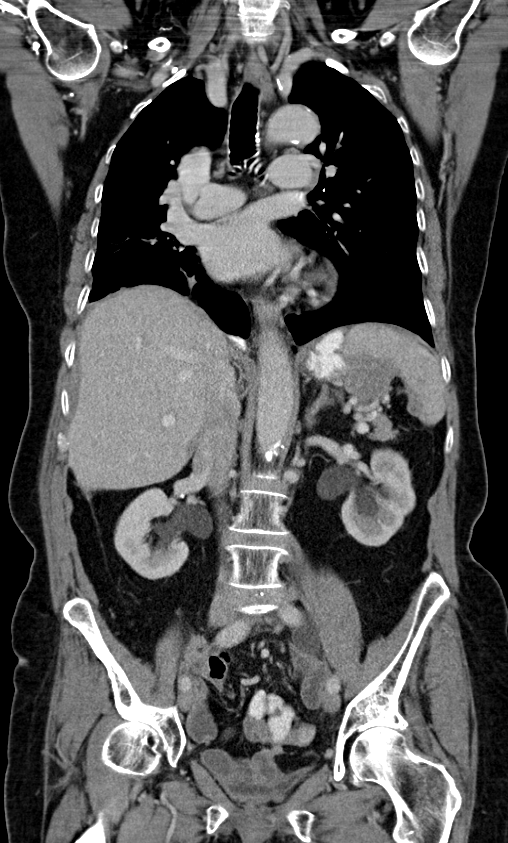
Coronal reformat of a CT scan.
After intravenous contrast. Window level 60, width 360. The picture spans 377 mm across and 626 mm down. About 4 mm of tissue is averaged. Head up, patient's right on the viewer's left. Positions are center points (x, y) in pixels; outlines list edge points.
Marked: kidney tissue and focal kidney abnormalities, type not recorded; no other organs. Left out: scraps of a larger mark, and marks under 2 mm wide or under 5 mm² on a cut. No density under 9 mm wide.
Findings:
Right kidney tissue: outline (152, 488) (157, 488) (163, 491) (167, 496) (167, 512) (162, 517) (155, 518) (148, 525) (146, 532) (146, 541) (150, 548) (159, 551) (164, 550) (166, 546) (175, 543) (184, 542) (188, 545) (188, 554) (182, 567) (176, 573) (159, 579) (148, 579) (139, 574) (123, 559) (117, 550) (115, 543) (115, 530) (119, 520) (124, 515) (124, 512) (128, 509) (135, 499) (145, 491). Left kidney tissue: outline (384, 448) (392, 449) (406, 460) (412, 474) (411, 486) (416, 497) (416, 503) (415, 507) (405, 516) (400, 527) (393, 536) (383, 546) (374, 547) (360, 543) (346, 529) (342, 521) (342, 506) (346, 499) (353, 497) (354, 503) (361, 513) (374, 515) (378, 511) (379, 508) (376, 503) (376, 499) (385, 497) (388, 494) (384, 488) (380, 484) (378, 484) (375, 479) (371, 465) (371, 458) (377, 451).
No focal abnormality is marked in either kidney on this image.